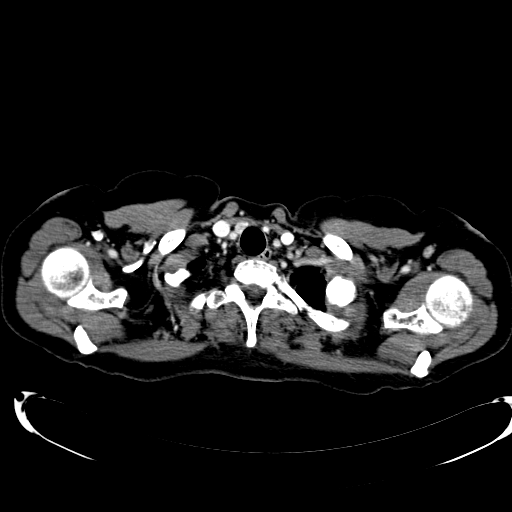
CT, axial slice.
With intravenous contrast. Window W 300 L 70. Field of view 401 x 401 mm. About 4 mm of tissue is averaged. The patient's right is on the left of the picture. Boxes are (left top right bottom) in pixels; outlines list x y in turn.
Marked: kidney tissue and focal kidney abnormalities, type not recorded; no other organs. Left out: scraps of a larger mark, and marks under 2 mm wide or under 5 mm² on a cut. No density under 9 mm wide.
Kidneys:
This slice is roughly 27 cm above the level of the kidneys and shows no kidney.